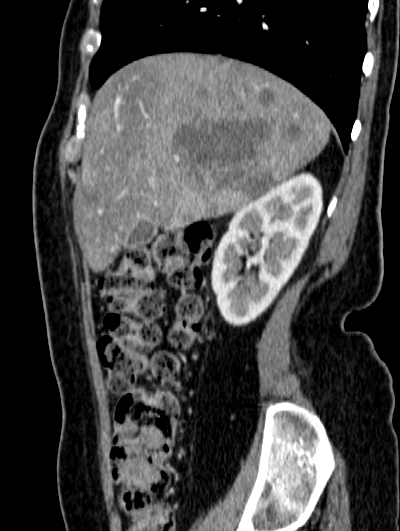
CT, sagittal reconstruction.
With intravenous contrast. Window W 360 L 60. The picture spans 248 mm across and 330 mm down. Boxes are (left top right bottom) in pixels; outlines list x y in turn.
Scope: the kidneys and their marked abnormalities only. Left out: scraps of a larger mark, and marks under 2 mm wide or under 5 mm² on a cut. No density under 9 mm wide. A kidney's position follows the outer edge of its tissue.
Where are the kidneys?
Right kidney (208 174 325 328).
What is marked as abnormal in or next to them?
No focal abnormality is marked in the right kidney on this image.